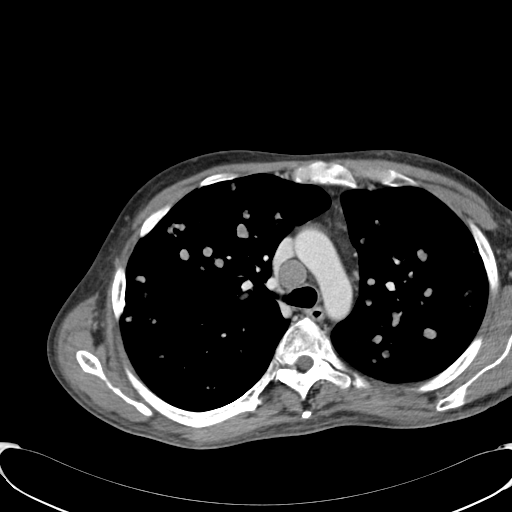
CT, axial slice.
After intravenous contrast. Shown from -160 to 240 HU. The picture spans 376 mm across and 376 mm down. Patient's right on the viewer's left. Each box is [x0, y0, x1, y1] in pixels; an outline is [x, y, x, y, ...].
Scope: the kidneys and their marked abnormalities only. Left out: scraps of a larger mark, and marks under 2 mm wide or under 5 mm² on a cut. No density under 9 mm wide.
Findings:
No kidney is on this slice, which lies roughly 18 cm above the level of the kidneys.